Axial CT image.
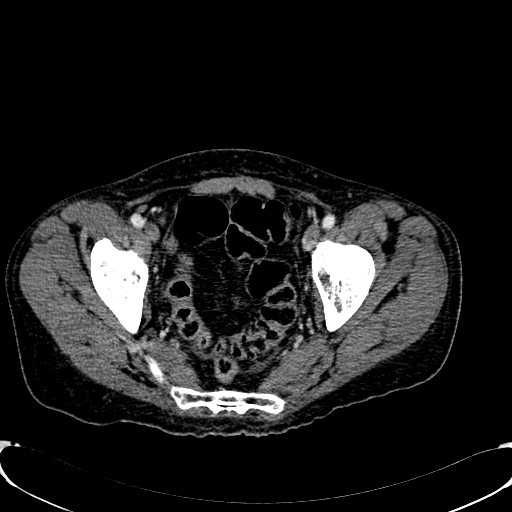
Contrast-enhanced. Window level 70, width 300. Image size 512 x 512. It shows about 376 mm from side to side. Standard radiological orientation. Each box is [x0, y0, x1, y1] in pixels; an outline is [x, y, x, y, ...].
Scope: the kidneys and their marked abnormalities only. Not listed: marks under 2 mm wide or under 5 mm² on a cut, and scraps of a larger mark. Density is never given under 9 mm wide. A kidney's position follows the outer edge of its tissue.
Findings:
No kidney is on this slice, which lies about 13 cm below the level of the kidneys.